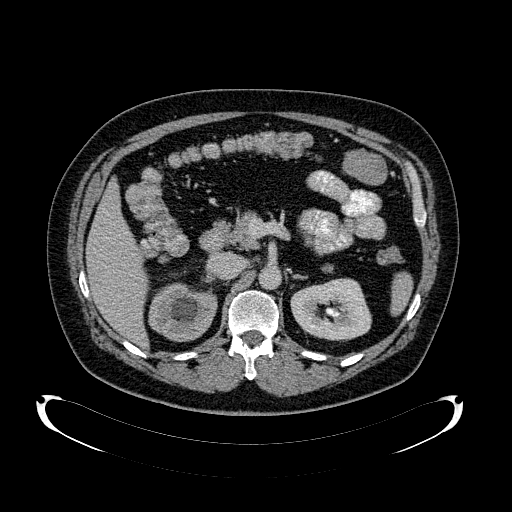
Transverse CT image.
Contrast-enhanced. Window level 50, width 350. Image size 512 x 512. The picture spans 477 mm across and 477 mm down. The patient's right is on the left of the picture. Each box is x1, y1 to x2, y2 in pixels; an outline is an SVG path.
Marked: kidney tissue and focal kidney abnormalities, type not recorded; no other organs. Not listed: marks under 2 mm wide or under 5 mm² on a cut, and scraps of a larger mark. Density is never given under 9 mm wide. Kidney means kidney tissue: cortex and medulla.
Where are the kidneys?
Right kidney x1=147 y1=281 x2=219 y2=343. Left kidney tissue: x1=289 y1=277 x2=372 y2=342.
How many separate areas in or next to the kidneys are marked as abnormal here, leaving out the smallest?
One.
- Right renal lesion, at x1=201 y1=273 x2=214 y2=287; seen only at its margin on this cut.
The left kidney shows no marked lesion here.